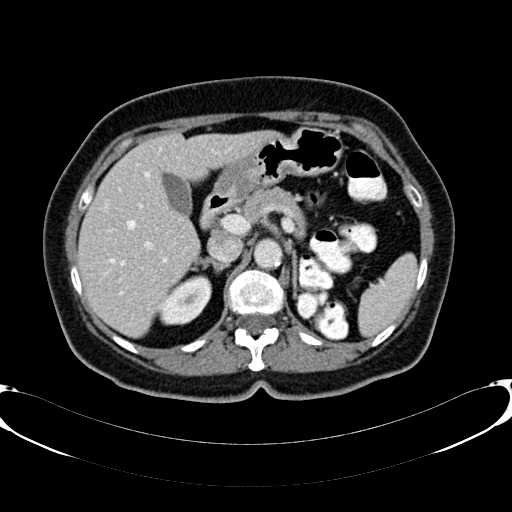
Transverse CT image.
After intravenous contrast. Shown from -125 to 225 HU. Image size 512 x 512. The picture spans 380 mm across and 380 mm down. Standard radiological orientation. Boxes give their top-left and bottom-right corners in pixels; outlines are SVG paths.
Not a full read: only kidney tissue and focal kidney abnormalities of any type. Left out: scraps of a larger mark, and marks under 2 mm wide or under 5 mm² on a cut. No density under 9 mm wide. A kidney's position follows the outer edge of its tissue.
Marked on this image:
Right kidney x1=159 y1=274 x2=214 y2=327; the slice crosses its upper pole. The left kidney is not seen on this cut.
The right kidney shows no marked focal abnormality here.